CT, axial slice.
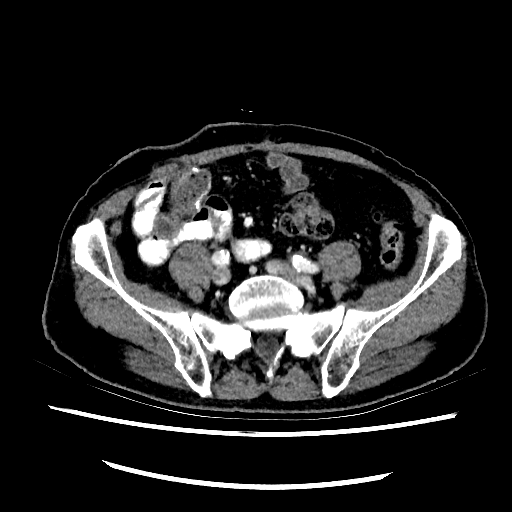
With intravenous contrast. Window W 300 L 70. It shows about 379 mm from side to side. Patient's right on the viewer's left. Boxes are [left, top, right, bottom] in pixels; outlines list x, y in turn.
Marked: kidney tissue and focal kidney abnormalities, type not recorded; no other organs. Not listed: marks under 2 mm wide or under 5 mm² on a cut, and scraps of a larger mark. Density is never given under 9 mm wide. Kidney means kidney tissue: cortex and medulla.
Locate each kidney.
No kidney is on this slice, which lies roughly 8 cm below the level of the kidneys.
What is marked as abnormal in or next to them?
None.